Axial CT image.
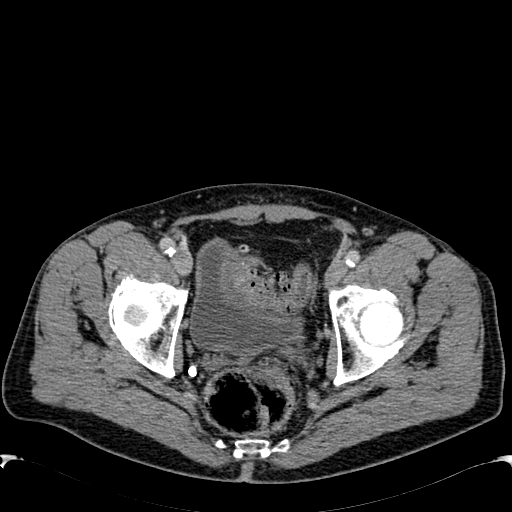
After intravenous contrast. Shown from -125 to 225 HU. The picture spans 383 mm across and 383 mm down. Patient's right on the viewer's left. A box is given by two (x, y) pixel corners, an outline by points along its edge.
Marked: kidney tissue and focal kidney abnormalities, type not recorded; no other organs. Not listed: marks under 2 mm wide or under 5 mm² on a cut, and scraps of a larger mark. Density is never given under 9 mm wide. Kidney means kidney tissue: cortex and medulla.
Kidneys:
This slice is roughly 15 cm below the level of the kidneys and shows no kidney.